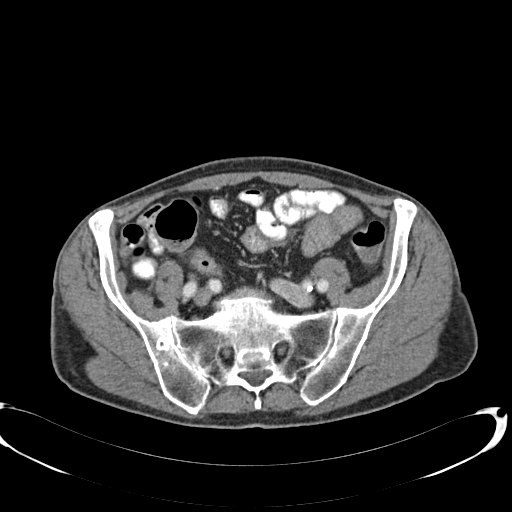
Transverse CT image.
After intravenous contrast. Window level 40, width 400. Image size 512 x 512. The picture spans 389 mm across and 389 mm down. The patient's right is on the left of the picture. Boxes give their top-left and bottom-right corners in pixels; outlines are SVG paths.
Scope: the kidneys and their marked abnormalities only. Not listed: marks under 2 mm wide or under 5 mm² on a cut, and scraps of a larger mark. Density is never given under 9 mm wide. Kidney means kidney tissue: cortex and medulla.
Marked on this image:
No kidney is on this slice, which lies about 9 cm below the level of the kidney.